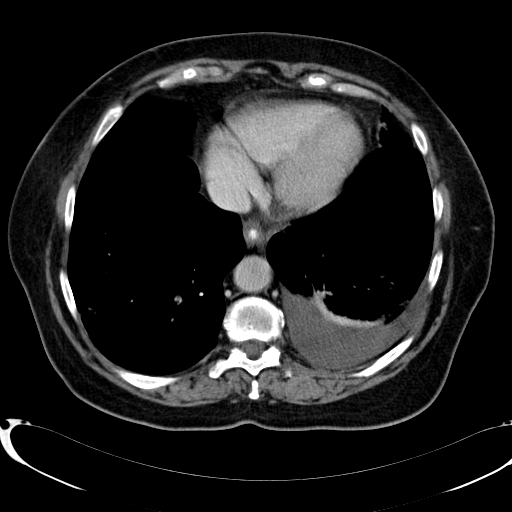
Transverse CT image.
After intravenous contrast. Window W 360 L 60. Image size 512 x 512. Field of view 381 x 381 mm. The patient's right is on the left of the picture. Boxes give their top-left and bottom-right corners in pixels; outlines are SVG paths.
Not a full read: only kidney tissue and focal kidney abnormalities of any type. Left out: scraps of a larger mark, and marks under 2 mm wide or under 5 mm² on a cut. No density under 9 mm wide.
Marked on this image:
The slice lies above the level of the kidneys, by roughly 5 cm; no kidney tissue is cut.